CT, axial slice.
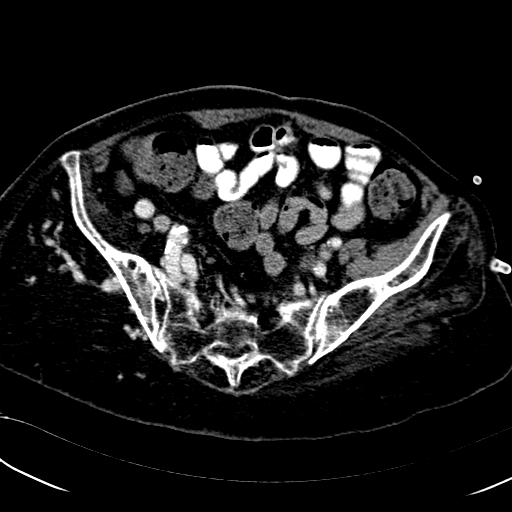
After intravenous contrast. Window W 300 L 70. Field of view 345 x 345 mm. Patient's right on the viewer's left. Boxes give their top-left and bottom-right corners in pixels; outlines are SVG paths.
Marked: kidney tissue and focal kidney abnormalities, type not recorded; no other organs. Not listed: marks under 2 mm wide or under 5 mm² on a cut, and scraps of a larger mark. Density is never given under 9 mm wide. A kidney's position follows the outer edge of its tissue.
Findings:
This slice is roughly 11 cm below the level of the kidney and shows no kidney.